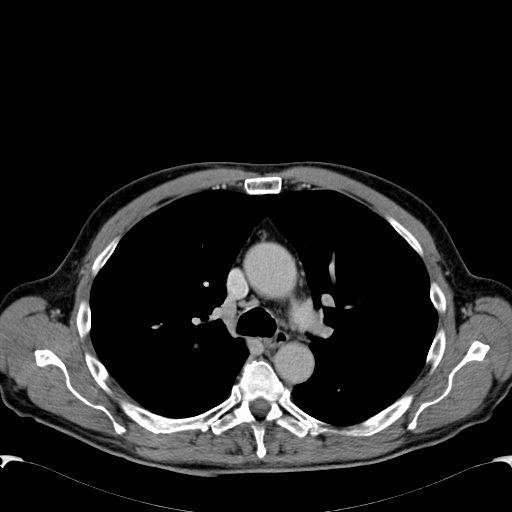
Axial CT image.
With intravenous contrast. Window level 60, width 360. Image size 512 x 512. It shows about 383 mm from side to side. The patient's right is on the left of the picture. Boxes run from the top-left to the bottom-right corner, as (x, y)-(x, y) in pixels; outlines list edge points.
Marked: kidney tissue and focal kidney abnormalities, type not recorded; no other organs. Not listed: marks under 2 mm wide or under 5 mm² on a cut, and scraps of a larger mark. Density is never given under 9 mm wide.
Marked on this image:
This slice is about 16 cm above the level of the kidneys and shows no kidney.